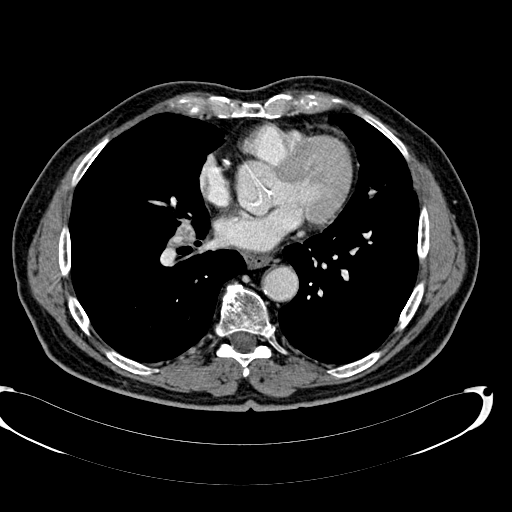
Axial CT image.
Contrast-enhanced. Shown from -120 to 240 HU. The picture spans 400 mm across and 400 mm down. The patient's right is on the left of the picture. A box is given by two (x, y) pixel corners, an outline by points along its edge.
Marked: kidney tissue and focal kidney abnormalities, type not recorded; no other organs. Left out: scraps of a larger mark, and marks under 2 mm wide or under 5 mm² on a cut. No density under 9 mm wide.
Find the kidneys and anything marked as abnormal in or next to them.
The slice lies above the level of the kidney, by about 12 cm; no kidney tissue is cut.